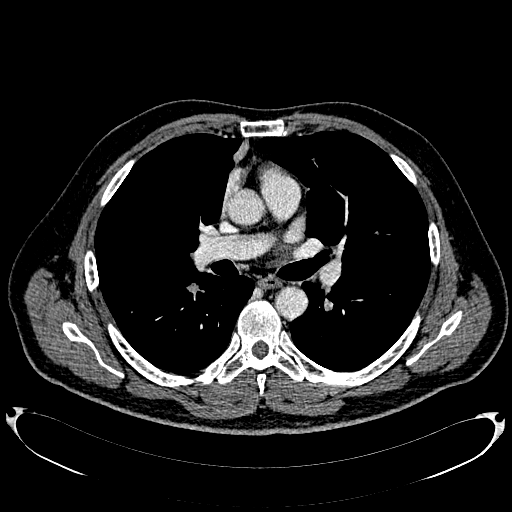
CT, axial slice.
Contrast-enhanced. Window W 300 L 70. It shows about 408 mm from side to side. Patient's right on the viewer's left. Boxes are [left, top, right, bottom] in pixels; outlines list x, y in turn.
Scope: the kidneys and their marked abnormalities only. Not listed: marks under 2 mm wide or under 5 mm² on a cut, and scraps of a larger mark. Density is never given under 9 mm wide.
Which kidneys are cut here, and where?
The slice lies above the level of the kidneys, by roughly 18 cm; no kidney tissue is cut.
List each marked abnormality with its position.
None.